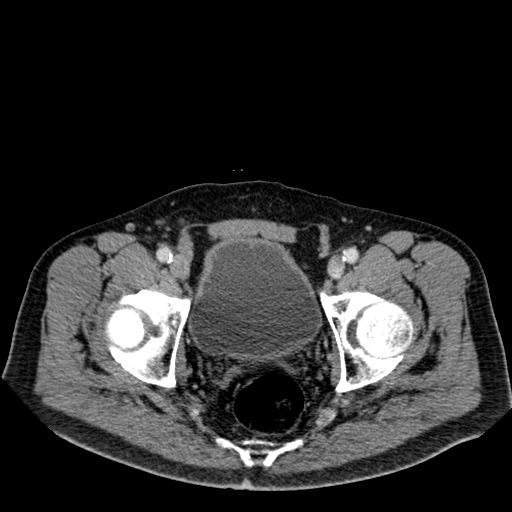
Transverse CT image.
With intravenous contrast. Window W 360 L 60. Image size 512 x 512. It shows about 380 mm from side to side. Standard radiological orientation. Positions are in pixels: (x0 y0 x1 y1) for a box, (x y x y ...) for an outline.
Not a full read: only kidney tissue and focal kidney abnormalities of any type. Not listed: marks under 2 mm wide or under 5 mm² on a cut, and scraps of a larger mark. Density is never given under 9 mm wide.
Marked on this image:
The slice lies below the level of the kidney, by roughly 14 cm; no kidney tissue is cut.